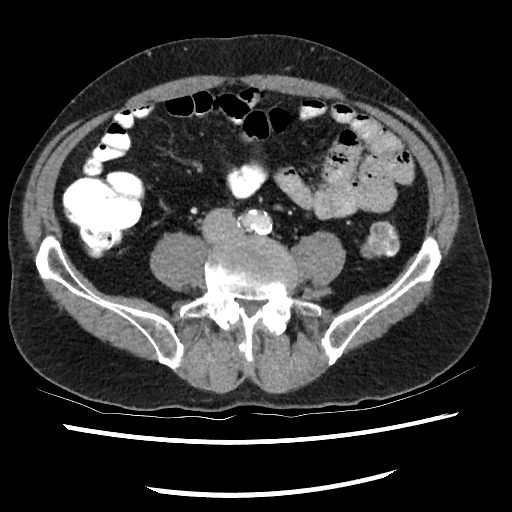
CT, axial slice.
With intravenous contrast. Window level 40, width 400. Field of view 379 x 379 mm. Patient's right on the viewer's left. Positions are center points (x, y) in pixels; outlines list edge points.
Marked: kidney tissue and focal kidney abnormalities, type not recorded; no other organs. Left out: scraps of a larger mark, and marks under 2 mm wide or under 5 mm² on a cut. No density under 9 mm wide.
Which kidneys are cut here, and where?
The slice lies below the level of the kidneys, by about 5 cm; no kidney tissue is cut.
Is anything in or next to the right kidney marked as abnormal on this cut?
No.
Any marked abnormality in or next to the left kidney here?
No.